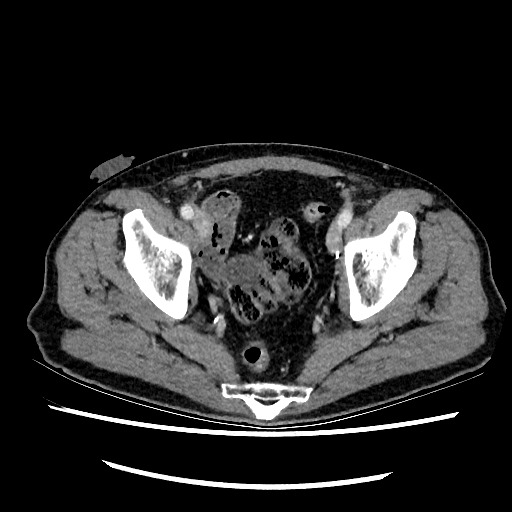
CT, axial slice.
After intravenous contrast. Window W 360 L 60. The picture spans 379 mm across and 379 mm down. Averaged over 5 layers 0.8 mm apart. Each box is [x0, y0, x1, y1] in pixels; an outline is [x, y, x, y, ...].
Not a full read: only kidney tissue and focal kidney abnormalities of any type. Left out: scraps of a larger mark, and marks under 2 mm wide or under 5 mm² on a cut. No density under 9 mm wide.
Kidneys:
This slice is about 15 cm below the level of the kidneys and shows no kidney.